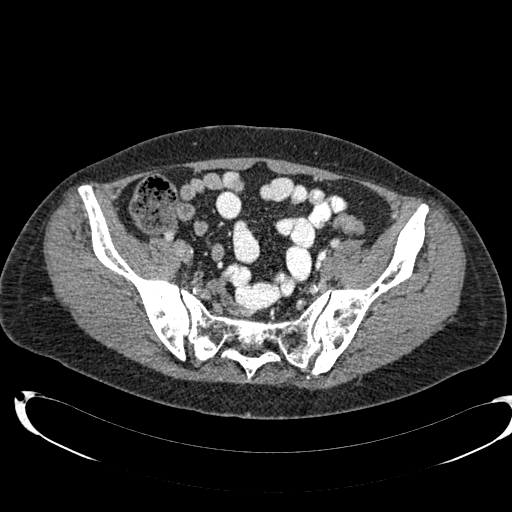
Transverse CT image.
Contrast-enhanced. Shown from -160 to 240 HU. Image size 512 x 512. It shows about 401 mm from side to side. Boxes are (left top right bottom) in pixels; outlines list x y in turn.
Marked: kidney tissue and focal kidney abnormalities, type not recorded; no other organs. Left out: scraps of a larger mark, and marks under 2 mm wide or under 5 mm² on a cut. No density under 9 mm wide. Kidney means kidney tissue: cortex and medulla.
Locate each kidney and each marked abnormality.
No kidney is on this slice, which lies about 6 cm below the level of the kidneys.